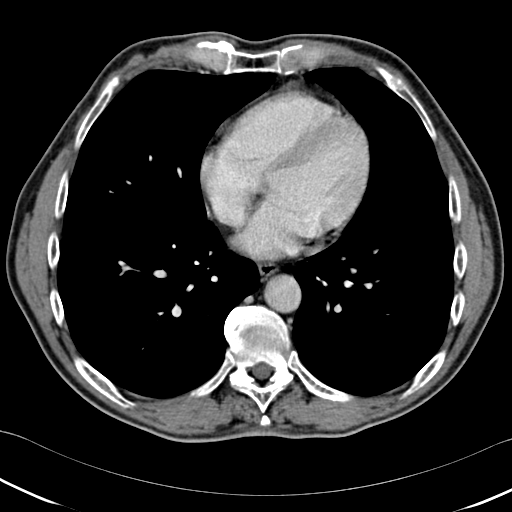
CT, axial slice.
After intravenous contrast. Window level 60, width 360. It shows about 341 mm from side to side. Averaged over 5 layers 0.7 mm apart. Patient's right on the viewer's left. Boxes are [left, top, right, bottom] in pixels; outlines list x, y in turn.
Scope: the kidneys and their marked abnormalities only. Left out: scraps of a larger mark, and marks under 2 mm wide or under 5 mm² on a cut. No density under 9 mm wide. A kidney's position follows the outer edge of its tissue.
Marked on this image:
No kidney is on this slice, which lies about 8 cm above the level of the kidneys.